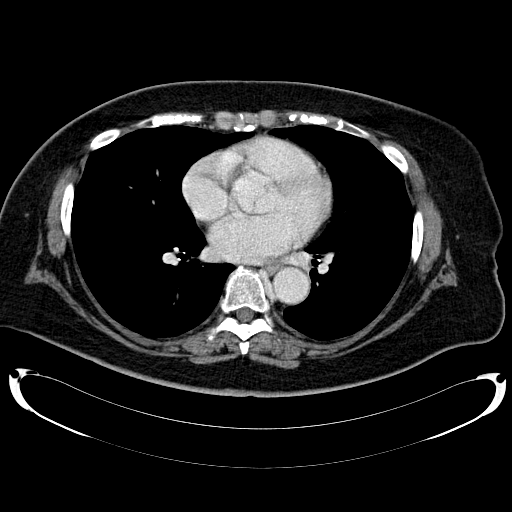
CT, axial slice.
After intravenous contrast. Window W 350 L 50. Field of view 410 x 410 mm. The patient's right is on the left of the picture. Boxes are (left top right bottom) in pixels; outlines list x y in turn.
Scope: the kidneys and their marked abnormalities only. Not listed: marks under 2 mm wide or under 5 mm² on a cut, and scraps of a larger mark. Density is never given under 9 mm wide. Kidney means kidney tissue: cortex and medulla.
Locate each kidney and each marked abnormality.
The slice lies above the level of the kidney, by roughly 16 cm; no kidney tissue is cut.